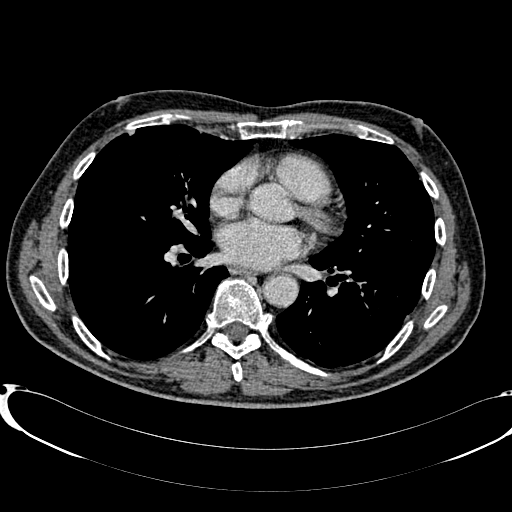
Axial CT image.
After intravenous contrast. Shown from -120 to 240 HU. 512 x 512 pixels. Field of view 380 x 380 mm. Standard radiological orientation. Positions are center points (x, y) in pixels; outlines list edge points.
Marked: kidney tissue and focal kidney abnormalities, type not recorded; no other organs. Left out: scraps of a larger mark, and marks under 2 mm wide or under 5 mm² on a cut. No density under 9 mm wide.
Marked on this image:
This slice is roughly 16 cm above the level of the kidney and shows no kidney.